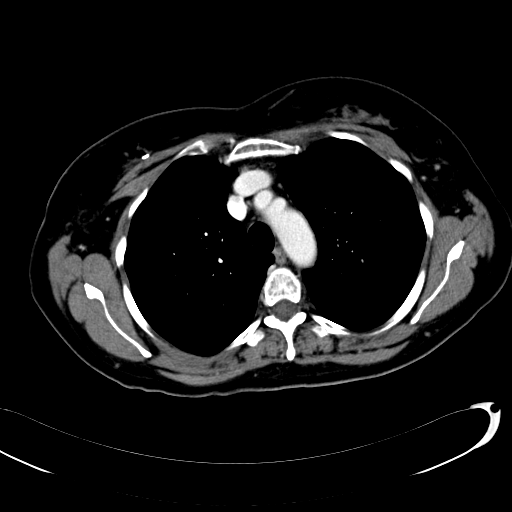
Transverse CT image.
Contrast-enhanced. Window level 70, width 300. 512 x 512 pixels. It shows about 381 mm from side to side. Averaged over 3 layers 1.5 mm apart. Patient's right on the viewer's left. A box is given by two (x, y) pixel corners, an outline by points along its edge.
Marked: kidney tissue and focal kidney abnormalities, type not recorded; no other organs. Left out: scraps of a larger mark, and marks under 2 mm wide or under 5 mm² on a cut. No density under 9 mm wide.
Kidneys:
This slice is about 21 cm above the level of the kidneys and shows no kidney.